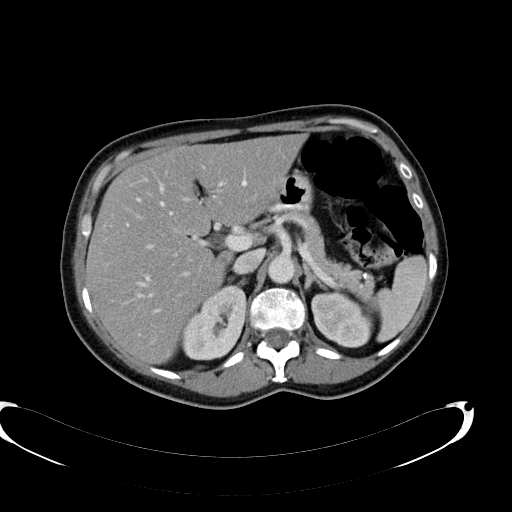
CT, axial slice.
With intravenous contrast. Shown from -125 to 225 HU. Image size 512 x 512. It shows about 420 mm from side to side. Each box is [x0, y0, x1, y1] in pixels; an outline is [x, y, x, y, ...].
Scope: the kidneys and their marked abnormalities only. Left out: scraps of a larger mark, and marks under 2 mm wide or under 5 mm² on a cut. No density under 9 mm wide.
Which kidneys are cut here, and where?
Right kidney tissue: [182, 284, 248, 362]; the slice crosses its upper third. The left renal parenchyma is at [310, 292, 373, 349], at the level of its upper third.
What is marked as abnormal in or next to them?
No focal lesion is recorded in either kidney on this cut.